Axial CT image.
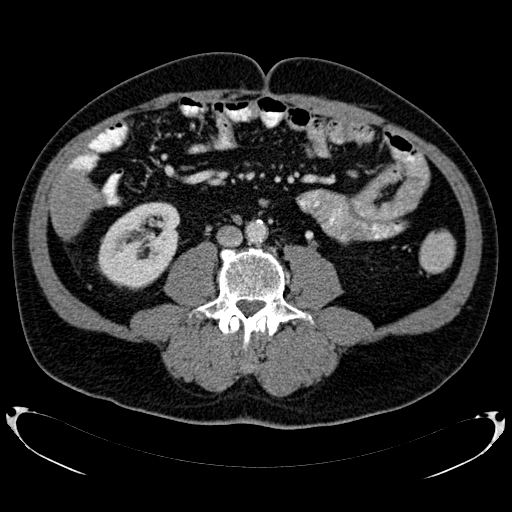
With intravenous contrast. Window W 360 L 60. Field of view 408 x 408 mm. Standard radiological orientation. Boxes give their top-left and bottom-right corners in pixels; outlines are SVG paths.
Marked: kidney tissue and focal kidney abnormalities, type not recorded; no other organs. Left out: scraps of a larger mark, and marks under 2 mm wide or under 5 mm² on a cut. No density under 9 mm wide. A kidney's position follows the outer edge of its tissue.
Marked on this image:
Right kidney tissue: outline M153 202L168 203L169 205L176 208L178 215L180 216L176 229L178 235L176 251L174 252L172 259L168 263L167 267H165L161 274L148 285L138 287L137 289L135 287L119 284L118 282H115L110 279L107 273L106 272L104 274L103 270H101L99 253L100 247L102 246L103 238L107 234L109 228L120 217L126 215L128 212H130L138 206Z. The left kidney is not seen on this cut.
No abnormality is recorded in the right kidney on this cut.